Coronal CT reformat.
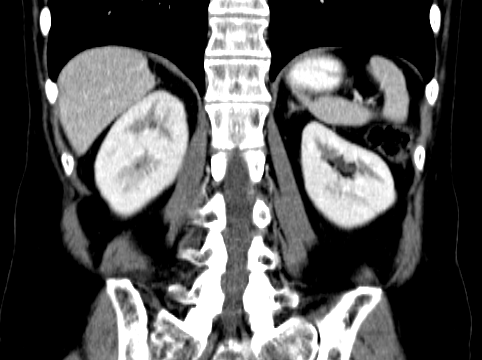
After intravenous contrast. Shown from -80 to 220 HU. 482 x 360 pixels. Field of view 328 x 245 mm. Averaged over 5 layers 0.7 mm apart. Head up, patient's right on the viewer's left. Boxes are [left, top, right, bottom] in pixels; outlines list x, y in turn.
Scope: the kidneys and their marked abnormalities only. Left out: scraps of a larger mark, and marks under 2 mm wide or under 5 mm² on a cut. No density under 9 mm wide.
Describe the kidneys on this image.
The right renal parenchyma is at [92, 86, 191, 218]. The left renal parenchyma is at [299, 119, 396, 229].
No focal abnormality is marked in either kidney on this image.